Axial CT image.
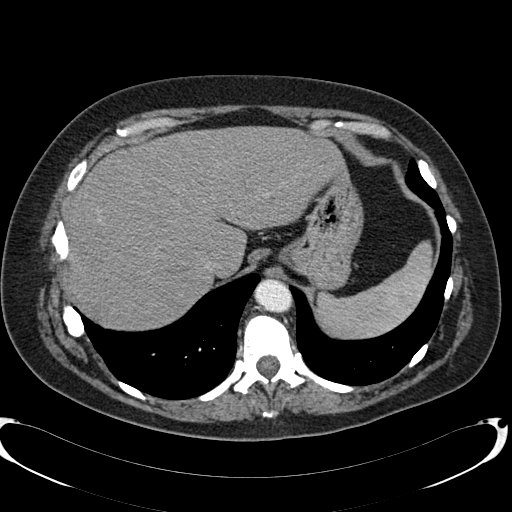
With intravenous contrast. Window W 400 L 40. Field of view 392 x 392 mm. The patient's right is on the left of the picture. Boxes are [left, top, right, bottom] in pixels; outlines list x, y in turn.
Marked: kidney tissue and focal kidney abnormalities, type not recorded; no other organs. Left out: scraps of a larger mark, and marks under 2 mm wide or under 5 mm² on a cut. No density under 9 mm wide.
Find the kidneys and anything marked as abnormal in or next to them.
The slice lies above the level of the kidneys, by about 5 cm; no kidney tissue is cut.